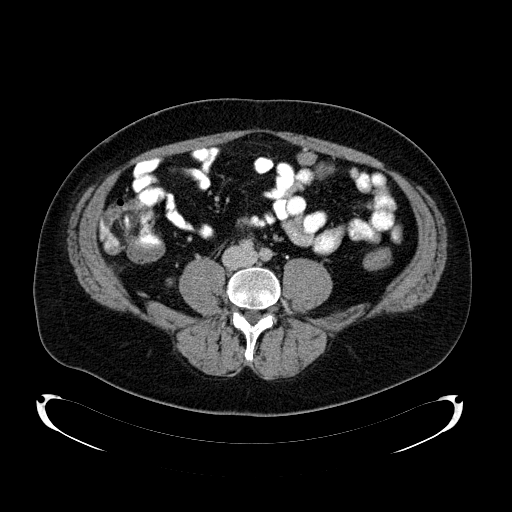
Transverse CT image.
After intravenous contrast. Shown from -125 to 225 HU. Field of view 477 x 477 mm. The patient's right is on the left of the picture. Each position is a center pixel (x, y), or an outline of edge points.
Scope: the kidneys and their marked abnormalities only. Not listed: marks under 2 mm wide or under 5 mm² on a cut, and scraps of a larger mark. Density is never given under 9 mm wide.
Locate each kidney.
The slice lies below the level of the kidneys, by roughly 4 cm; no kidney tissue is cut.
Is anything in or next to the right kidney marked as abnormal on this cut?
No.
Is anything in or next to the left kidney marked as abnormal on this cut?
No.